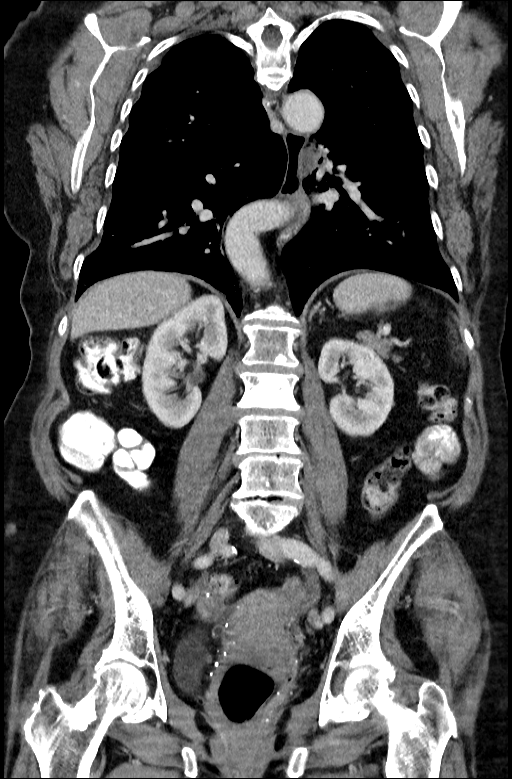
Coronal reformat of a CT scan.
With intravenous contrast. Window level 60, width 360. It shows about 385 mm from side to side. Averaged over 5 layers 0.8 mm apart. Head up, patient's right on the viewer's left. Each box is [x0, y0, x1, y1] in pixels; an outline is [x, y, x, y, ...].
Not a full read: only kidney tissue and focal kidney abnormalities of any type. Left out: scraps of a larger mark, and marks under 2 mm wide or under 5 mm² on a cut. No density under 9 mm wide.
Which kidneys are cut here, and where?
Right kidney tissue: outline [204, 295, 216, 296, 222, 303, 224, 310, 224, 322, 227, 328, 228, 338, 226, 352, 222, 358, 218, 360, 209, 357, 201, 351, 200, 340, 202, 331, 204, 329, 202, 326, 199, 326, 197, 330, 190, 333, 188, 335, 188, 343, 184, 347, 181, 347, 175, 351, 178, 355, 187, 363, 177, 365, 175, 367, 177, 370, 176, 378, 172, 388, 167, 393, 175, 395, 180, 398, 184, 398, 186, 396, 186, 393, 195, 387, 200, 389, 202, 402, 198, 411, 189, 423, 177, 428, 170, 428, 164, 425, 150, 409, 143, 394, 142, 374, 147, 349, 149, 345, 149, 340, 162, 323, 170, 318, 179, 309]. Left kidney tissue: outline [331, 339, 351, 340, 372, 349, 381, 359, 393, 380, 394, 405, 381, 426, 370, 435, 347, 435, 338, 428, 332, 418, 330, 412, 330, 402, 336, 395, 339, 393, 346, 393, 350, 398, 355, 400, 370, 391, 373, 387, 369, 382, 355, 375, 354, 369, 347, 358, 343, 358, 339, 361, 337, 378, 333, 382, 326, 382, 320, 378, 318, 369, 321, 352, 326, 343].
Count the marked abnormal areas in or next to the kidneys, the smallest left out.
None.
No focal abnormality is marked in either kidney on this image.